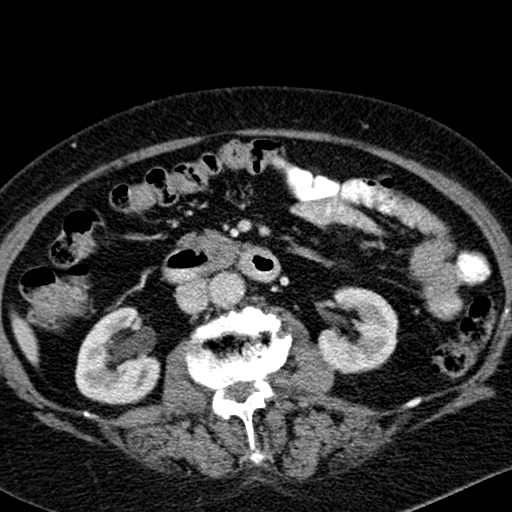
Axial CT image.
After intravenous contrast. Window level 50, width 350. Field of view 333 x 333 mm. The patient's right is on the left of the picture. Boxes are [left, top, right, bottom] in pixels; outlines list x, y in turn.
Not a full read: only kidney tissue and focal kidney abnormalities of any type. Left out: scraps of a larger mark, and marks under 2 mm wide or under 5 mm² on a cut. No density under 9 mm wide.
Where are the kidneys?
Right kidney [75, 306, 160, 405]; the slice crosses its mid portion. Left kidney [316, 286, 400, 374]; the slice crosses its mid portion.
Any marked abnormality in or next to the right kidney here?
No. No focal abnormality is marked in the right kidney on this image.
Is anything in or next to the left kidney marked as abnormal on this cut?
No. No focal abnormality is marked in the left kidney on this image.